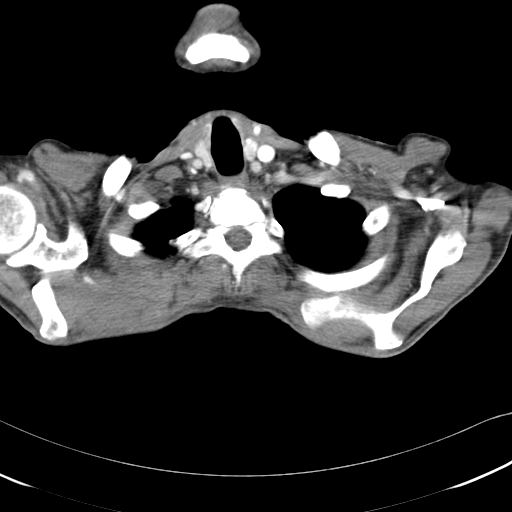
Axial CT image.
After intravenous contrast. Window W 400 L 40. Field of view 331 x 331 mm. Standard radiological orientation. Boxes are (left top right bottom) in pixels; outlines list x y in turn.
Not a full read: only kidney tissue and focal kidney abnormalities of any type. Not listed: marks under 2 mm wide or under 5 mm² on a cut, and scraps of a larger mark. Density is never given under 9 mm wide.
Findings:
No kidney is on this slice, which lies about 23 cm above the level of the kidneys.